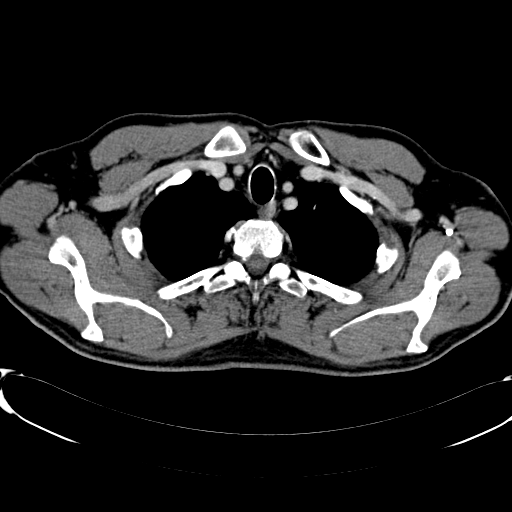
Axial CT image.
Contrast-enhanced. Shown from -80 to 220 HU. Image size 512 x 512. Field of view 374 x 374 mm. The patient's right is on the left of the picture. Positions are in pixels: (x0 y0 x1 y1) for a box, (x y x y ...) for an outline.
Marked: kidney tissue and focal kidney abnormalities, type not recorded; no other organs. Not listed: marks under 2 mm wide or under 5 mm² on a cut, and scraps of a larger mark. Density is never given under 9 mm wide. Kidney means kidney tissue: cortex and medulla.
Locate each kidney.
The slice lies above the level of the kidneys, by about 24 cm; no kidney tissue is cut.
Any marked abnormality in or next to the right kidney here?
No.
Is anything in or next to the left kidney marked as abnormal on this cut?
No.